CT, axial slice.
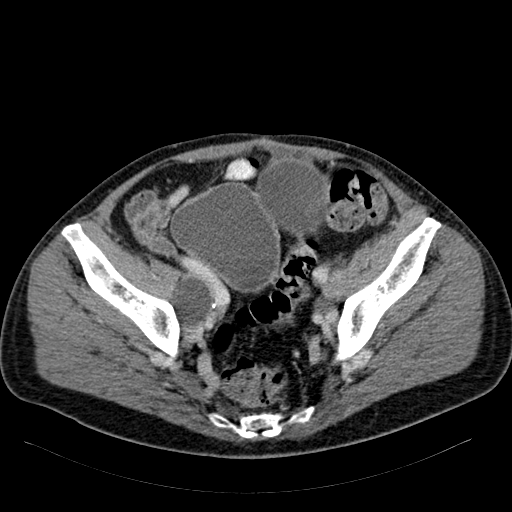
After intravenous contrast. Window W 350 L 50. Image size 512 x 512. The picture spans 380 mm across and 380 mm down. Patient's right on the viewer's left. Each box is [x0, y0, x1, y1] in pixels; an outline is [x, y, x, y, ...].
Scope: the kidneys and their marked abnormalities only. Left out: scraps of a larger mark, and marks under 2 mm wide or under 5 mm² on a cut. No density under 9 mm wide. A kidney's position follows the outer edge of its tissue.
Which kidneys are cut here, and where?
No kidney is on this slice, which lies roughly 10 cm below the level of the kidneys.
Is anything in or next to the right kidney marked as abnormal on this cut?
No.
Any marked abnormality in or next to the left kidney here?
No.